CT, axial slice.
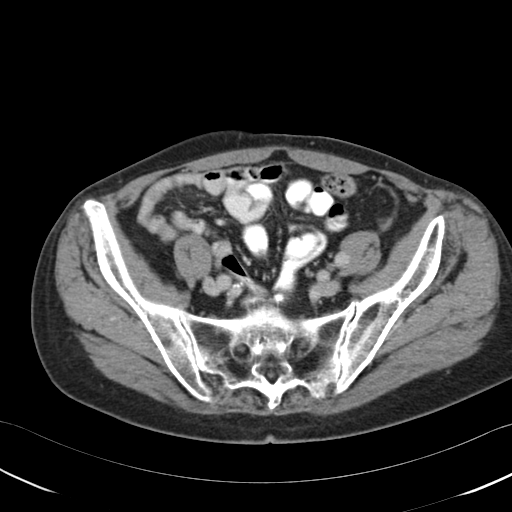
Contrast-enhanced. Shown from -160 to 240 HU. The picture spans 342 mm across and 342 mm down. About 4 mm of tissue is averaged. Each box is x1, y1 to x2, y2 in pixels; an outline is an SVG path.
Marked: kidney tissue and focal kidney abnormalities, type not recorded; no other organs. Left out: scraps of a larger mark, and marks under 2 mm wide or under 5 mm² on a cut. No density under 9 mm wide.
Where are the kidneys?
This slice is roughly 7 cm below the level of the kidneys and shows no kidney.
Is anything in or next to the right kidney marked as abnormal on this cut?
No.
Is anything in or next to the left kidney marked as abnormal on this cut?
No.